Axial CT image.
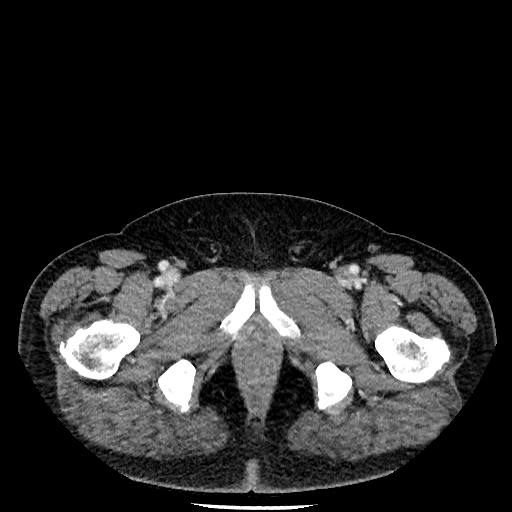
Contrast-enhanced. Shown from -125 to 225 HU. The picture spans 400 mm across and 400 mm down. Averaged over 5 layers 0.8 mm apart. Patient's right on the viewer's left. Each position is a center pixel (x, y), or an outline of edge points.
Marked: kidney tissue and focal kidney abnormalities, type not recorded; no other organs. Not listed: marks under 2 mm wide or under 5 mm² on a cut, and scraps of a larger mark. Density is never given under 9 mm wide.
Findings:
No kidney is on this slice, which lies about 20 cm below the level of the kidney.